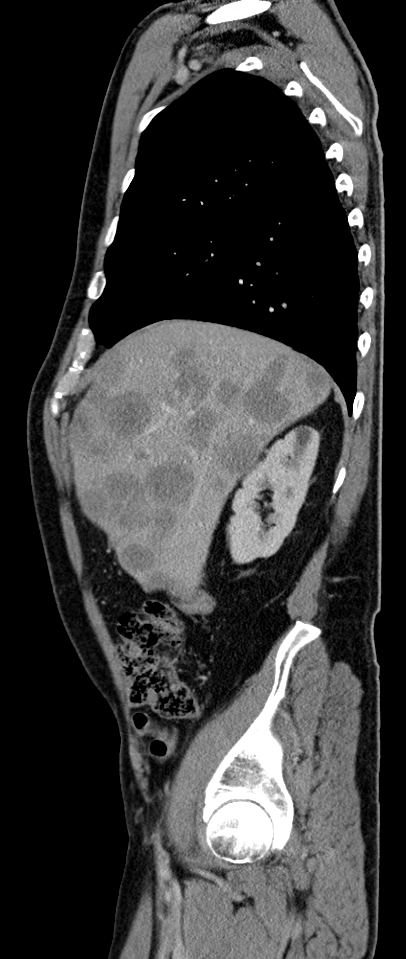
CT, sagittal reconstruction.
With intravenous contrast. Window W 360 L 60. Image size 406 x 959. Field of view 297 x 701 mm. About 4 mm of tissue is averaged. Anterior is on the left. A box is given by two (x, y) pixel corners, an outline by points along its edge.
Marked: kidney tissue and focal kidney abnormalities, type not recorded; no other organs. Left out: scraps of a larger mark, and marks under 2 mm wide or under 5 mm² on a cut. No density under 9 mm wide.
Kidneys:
Right kidney tissue: outline (309, 428) (316, 430) (319, 433) (318, 453) (315, 459) (315, 464) (308, 484) (307, 492) (305, 494) (304, 502) (297, 513) (296, 521) (292, 531) (286, 537) (279, 549) (271, 556) (265, 559) (256, 559) (249, 563) (236, 563) (231, 555) (228, 530) (231, 517) (234, 514) (233, 502) (235, 494) (241, 488) (242, 482) (245, 477) (266, 457) (271, 447) (293, 429) (297, 429) (295, 452) (298, 454) (301, 453) (310, 439).
- Lesion of the right kidney, upper pole, 2.2 x 1.2 cm, at (293, 424)-(312, 455); mean about 20 HU, darker than the nearby kidney tissue (about 115 HU).